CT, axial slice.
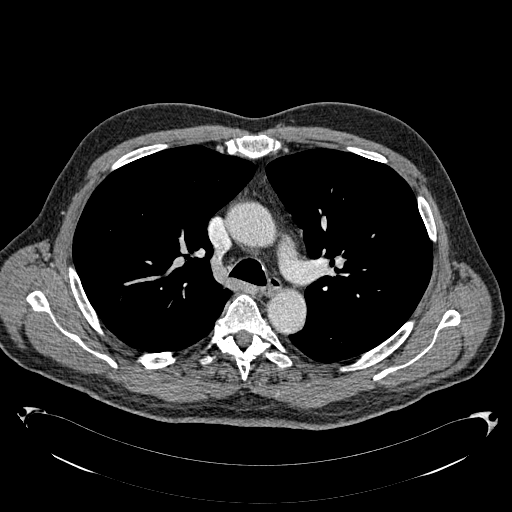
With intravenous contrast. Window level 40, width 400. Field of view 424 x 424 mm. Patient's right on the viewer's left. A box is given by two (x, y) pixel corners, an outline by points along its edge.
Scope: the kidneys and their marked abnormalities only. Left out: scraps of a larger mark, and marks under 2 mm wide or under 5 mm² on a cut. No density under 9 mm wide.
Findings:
The slice lies above the level of the kidney, by roughly 18 cm; no kidney tissue is cut.